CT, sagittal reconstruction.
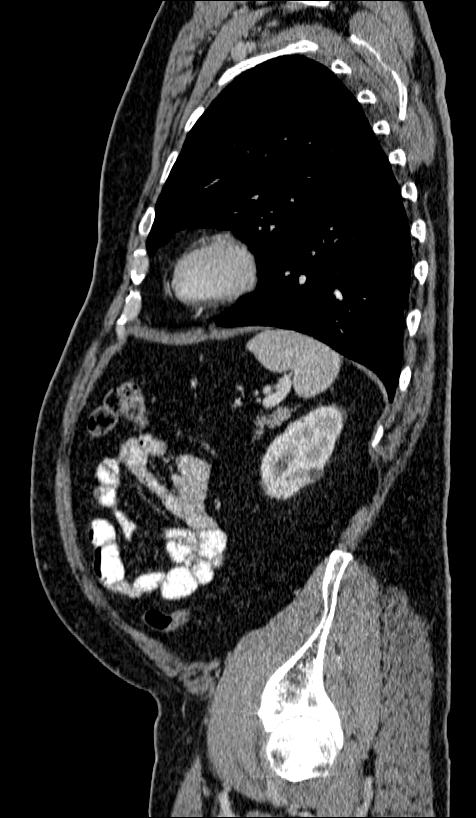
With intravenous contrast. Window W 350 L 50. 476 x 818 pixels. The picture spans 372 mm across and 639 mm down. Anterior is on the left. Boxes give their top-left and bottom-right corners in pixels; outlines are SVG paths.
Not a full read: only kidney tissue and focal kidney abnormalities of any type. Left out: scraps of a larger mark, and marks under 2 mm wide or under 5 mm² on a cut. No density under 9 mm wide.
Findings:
Left kidney tissue: outline M324 407H332L333 409H337L340 411L342 419L341 434L335 445L334 451L331 457L329 458L328 463L322 470L317 467H309L306 473L310 482L300 490L299 493L294 497H290L285 501H278L272 497H267L264 493V487L261 482V463L267 448L276 436L286 430L293 422L304 417L311 411L323 409Z.
- 15 x 9 mm lesion of the left kidney, at x1=275 y1=456 x2=289 y2=475.
- Lesion of the left kidney, at x1=285 y1=477 x2=291 y2=483; under 5 mm on this cut.
- Lesion of the left kidney, at x1=305 y1=466 x2=325 y2=483; seen only at its margin on this cut.